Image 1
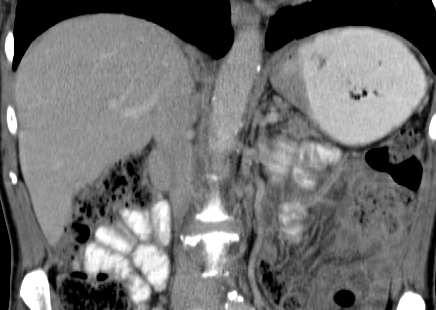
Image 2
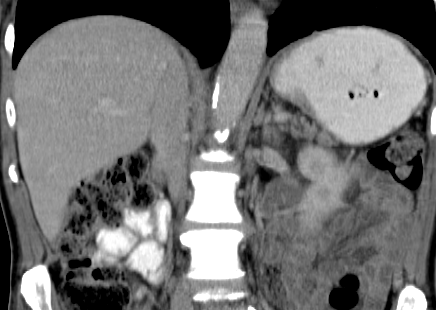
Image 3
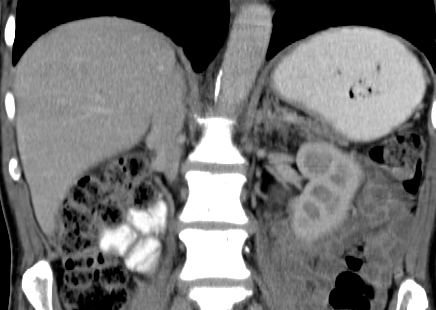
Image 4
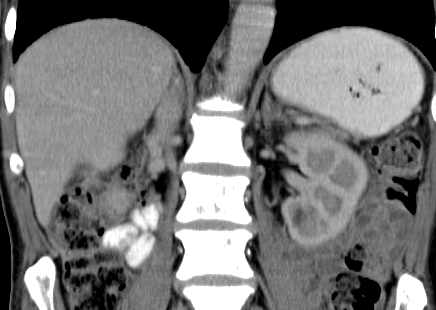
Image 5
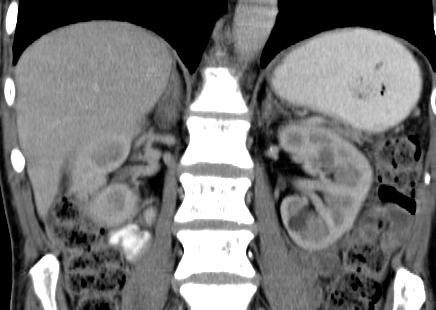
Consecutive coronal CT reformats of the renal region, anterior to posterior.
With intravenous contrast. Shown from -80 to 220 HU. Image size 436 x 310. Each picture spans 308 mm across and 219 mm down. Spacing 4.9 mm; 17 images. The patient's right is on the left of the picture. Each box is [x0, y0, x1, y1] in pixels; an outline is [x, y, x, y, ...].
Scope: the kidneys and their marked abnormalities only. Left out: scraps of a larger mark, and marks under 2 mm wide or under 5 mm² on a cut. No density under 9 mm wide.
The left kidney comes into view on image 2. Right kidney: first seen on image 4. On image 5, right kidney [70, 123, 147, 228] and left kidney outline [291, 121, 315, 125, 338, 133, 355, 146, 362, 154, 365, 155, 372, 168, 372, 186, 367, 193, 357, 216, 348, 229, 333, 244, 322, 250, 308, 250, 302, 248, 290, 237, 281, 218, 280, 207, 285, 197, 302, 197, 303, 192, 315, 191, 317, 195, 308, 197, 309, 200, 307, 202, 307, 208, 302, 209, 296, 216, 292, 217, 289, 222, 289, 226, 292, 229, 299, 231, 306, 226, 306, 220, 309, 213, 315, 213, 317, 211, 317, 205, 324, 205, 327, 202, 327, 199, 323, 196, 322, 189, 317, 182, 319, 178, 307, 172, 303, 166, 297, 162, 295, 154, 285, 151, 283, 149, 278, 134, 281, 127]. The left kidney shows a focal abnormality that goes on past image 5.
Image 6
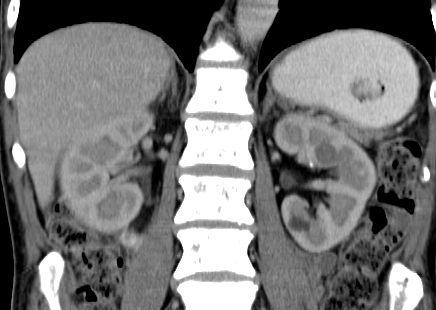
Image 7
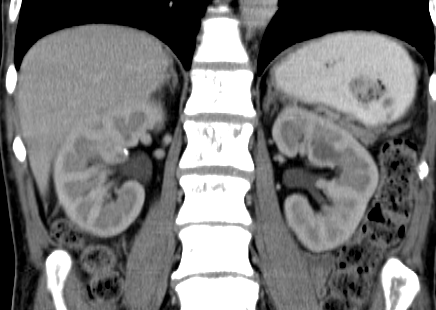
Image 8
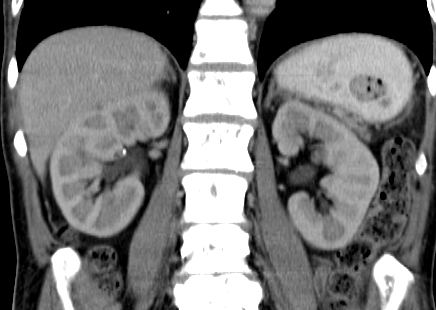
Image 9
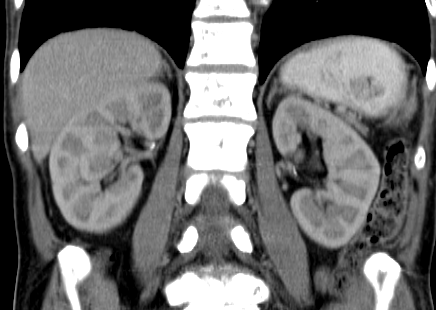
On image 9, right kidney [47, 80, 173, 236] and left kidney [270, 95, 382, 250]. 17 mm focal abnormality of the left kidney, medial lower pole, on images 4 to 6, widest on image 5 at [288, 207, 310, 232]; about 10 HU inside, near water density. The left kidney has a focal abnormality of 14 mm, anterior interpolar region, on images 6 to 7, widest on image 7 at [316, 141, 334, 160]; mean about 35 HU, hypodense to the adjacent parenchyma (75 HU). Another focal abnormality on the left continues beyond image 9.
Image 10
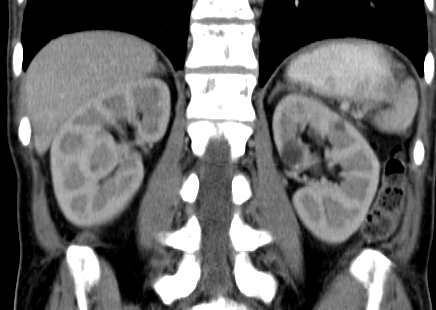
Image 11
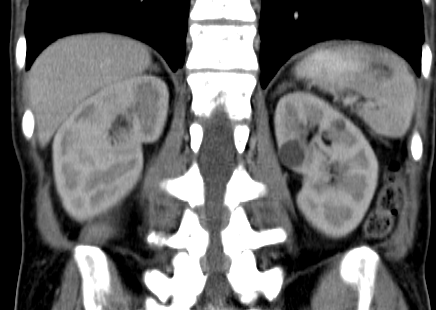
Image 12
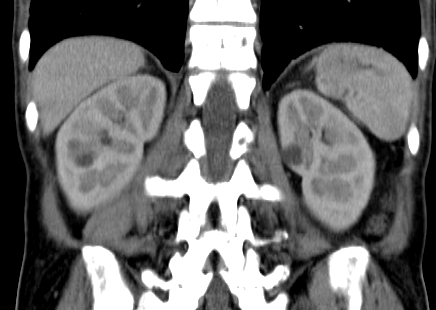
On image 12, right kidney [54, 72, 168, 214] and left kidney outline [294, 89, 309, 89, 315, 94, 323, 97, 339, 109, 353, 121, 364, 134, 371, 152, 374, 156, 374, 181, 370, 198, 358, 219, 350, 227, 343, 229, 331, 228, 314, 216, 302, 202, 302, 177, 290, 168, 290, 165, 297, 165, 300, 162, 301, 150, 295, 146, 282, 150, 278, 130, 278, 113, 280, 102, 286, 94, 291, 93]. Right renal focal abnormality, at the junction of the lower pole and interpolar region, seen on image 10, [89, 164, 100, 171]. Focal abnormality of the left kidney, lateral part, at the junction of the interpolar region and upper pole, 11 mm, on images 10 to 11, widest on image 11 at [331, 118, 347, 134]; mean about 25 HU, hypodense to the adjacent parenchyma (85 HU). 20 mm focal abnormality of the left kidney, medial part, at the junction of the interpolar region and upper pole, seen from image 9 to 12; on image 11 it is at [277, 139, 305, 169]; mean about 10 HU, near water density, lower than the kidney tissue beside it (about 75 HU). A further focal abnormality on the right goes on past image 12.
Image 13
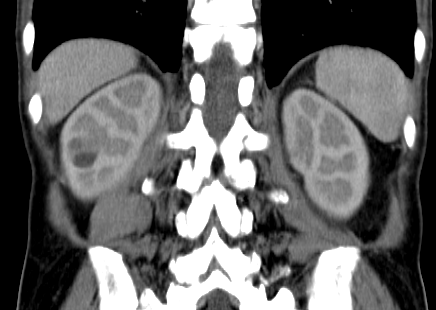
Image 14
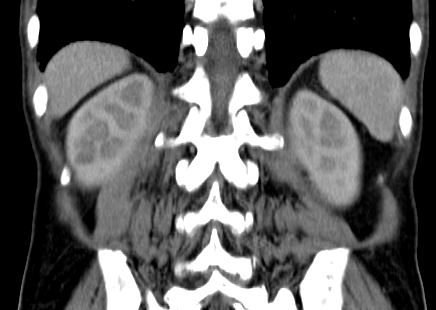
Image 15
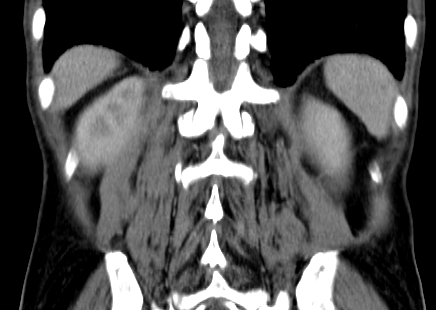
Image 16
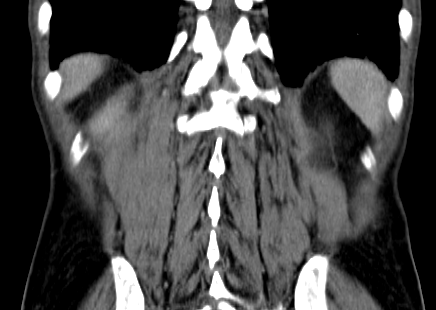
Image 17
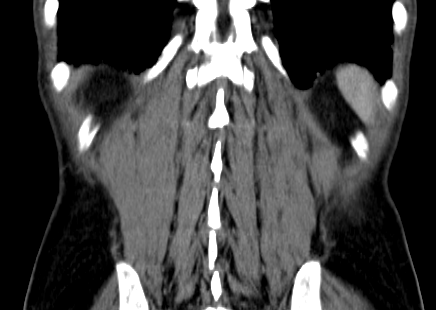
On image 13, right kidney [59, 70, 164, 203] and left kidney [280, 87, 372, 220]. 18 mm focal abnormality of the right kidney, posterior interpolar region, on images 12 to 14, widest on image 13 at [72, 150, 98, 169]; average density 15 HU, near water density. The left kidney ends on image 15. The right kidney ends on image 16.
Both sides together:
The right kidney measures about 12.5 cm from pole to pole (tissue volume about 230 mL), with two marked focal abnormalities.
The left kidney measures about 12 cm from pole to pole (tissue volume about 240 mL), with four marked focal abnormalities.